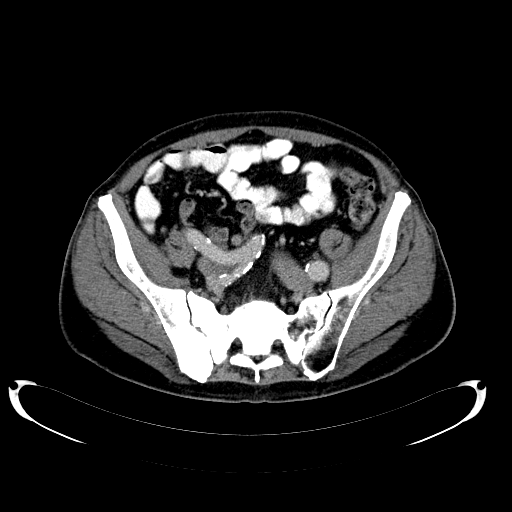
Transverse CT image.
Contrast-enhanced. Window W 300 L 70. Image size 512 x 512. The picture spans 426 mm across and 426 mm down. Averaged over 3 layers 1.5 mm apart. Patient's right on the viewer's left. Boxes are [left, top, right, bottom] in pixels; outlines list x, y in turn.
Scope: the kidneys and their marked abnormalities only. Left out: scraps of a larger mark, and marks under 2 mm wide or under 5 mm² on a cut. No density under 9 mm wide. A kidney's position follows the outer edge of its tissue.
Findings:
This slice is roughly 8 cm below the level of the kidneys and shows no kidney.